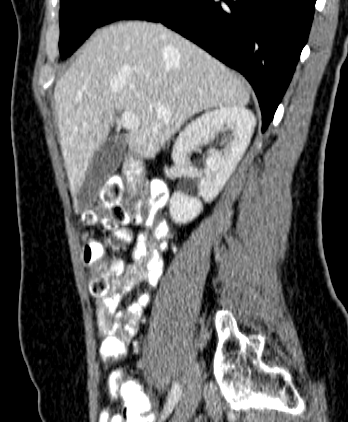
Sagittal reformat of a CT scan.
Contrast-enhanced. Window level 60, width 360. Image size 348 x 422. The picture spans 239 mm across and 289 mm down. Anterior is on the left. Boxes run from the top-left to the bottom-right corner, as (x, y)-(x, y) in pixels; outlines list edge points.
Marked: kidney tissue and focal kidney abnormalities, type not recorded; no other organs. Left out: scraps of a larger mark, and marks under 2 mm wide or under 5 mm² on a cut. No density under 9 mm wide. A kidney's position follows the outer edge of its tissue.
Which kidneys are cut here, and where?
Right kidney tissue: outline (219, 107) (245, 107) (256, 119) (256, 127) (250, 137) (243, 157) (225, 183) (225, 185) (218, 192) (218, 194) (213, 199) (202, 199) (200, 201) (200, 210) (195, 217) (188, 221) (174, 221) (171, 216) (171, 200) (175, 193) (182, 190) (189, 195) (195, 195) (197, 193) (197, 187) (202, 176) (187, 175) (185, 177) (170, 177) (170, 171) (200, 171) (205, 165) (206, 158) (208, 156) (210, 149) (220, 149) (222, 147) (222, 141) (225, 135) (223, 132) (221, 133) (218, 136) (216, 136) (210, 144) (203, 147) (199, 153) (192, 153) (187, 159) (187, 166) (174, 166) (173, 153) (175, 141) (180, 133) (195, 118) (197, 118) (201, 114) (217, 109).
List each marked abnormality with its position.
The right kidney shows no marked lesion here.